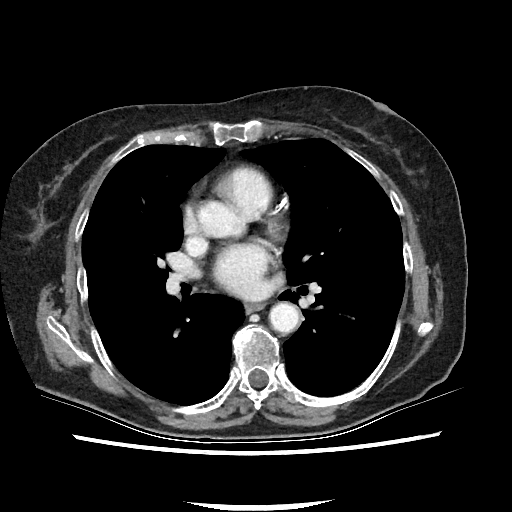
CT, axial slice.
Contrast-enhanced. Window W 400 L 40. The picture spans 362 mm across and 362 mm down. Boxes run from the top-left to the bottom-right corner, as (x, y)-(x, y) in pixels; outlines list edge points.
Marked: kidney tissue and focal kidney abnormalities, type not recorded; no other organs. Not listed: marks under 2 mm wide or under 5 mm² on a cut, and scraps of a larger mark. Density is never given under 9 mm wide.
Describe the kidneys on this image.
The slice lies above the level of the kidneys, by about 13 cm; no kidney tissue is cut.